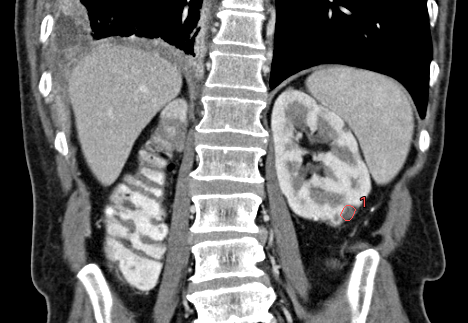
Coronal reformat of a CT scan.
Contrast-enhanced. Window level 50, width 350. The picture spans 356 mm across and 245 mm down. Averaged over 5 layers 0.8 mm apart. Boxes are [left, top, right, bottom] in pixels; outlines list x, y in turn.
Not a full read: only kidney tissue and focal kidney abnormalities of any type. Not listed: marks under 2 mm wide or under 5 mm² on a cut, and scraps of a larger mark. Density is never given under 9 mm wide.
There is no right kidney. Left kidney tissue: outline [289, 88, 303, 91, 310, 97, 312, 97, 319, 105, 325, 109, 334, 111, 339, 116, 344, 125, 343, 129, 353, 134, 358, 144, 360, 157, 365, 163, 370, 175, 371, 190, 367, 198, 356, 211, 352, 208, 348, 207, 342, 215, 345, 220, 338, 225, 321, 221, 310, 220, 298, 216, 289, 206, 288, 200, 280, 188, 276, 168, 275, 143, 272, 132, 271, 119, 276, 100, 283, 91].
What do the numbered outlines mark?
1. The left kidney has an abnormality of 10 x 9 mm, lateral lower pole.
Marked but not outlined on the picture:
Abnormality of the left kidney, at [339, 202, 346, 206]; only its edge is cut here.
6 x 4 mm abnormality of the left kidney, lateral part, at [342, 124, 350, 133].